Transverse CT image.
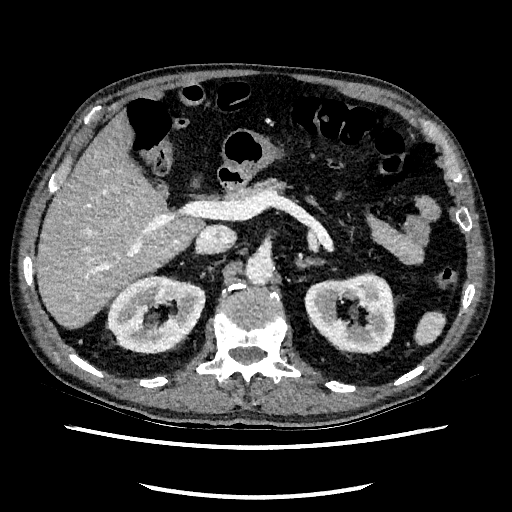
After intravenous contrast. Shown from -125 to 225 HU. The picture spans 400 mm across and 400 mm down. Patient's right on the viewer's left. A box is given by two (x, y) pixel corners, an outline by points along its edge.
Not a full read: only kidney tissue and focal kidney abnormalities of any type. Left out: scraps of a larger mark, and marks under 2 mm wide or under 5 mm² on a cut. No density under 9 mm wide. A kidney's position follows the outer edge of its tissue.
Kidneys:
The right renal parenchyma is at (106, 274)-(208, 355). Left kidney (303, 272)-(396, 355).
The right kidney shows no marked lesion here.